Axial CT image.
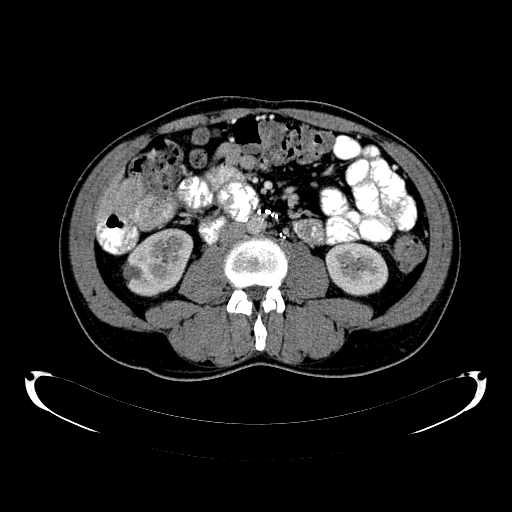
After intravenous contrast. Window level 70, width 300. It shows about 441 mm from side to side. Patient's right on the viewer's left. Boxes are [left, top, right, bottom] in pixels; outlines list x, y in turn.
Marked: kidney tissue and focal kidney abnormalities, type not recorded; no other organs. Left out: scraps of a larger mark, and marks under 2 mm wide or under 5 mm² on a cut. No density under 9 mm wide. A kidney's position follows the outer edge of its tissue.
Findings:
Right kidney tissue: outline [166, 229, 179, 229, 181, 231, 185, 231, 192, 238, 192, 252, 190, 253, 185, 269, 183, 270, 179, 281, 173, 288, 161, 291, 156, 295, 147, 296, 136, 294, 129, 288, 128, 279, 132, 280, 138, 278, 141, 272, 137, 267, 129, 267, 124, 271, 124, 266, 127, 264, 130, 254, 146, 238, 153, 235, 154, 233], cut through its lower third. The left renal parenchyma is at [324, 241, 390, 297]; the slice crosses its lower third.
The right kidney has a lesion of 14 mm, lateral part, at [123, 266, 142, 281]; attenuation near 30 HU, darker than the nearby kidney tissue (about 120 HU).
The left kidney shows no marked lesion here.